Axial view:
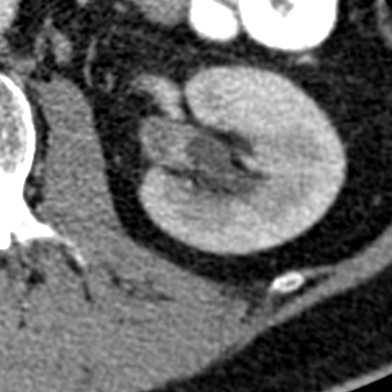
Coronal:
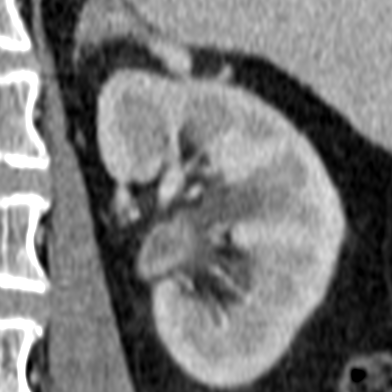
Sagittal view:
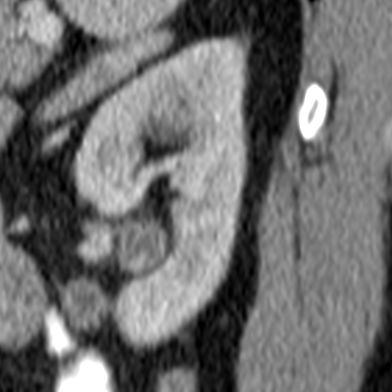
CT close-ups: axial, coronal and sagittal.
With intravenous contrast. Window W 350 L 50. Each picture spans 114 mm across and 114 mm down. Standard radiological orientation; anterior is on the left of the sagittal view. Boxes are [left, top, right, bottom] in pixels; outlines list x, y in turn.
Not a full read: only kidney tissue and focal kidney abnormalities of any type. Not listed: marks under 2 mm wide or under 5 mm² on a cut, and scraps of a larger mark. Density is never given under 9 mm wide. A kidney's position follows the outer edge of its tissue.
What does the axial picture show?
Left kidney tissue: outline [215, 67, 258, 67, 285, 75, 291, 83, 299, 86, 306, 93, 306, 96, 320, 107, 326, 118, 331, 121, 340, 141, 345, 143, 345, 154, 348, 158, 345, 185, 339, 189, 331, 208, 326, 210, 313, 228, 302, 234, 282, 240, 281, 244, 274, 248, 234, 253, 232, 251, 208, 251, 195, 245, 187, 245, 184, 240, 178, 239, 167, 231, 162, 231, 152, 216, 147, 213, 141, 200, 142, 179, 153, 170, 166, 170, 171, 175, 188, 181, 193, 189, 215, 192, 219, 195, 234, 195, 256, 184, 258, 180, 256, 154, 245, 142, 244, 135, 236, 133, 229, 128, 220, 128, 217, 125, 204, 125, 192, 113, 189, 102, 186, 99, 186, 85, 189, 79, 200, 70, 209, 70], at the level of its mid portion.
11 x 10 mm lesion in the left renal pelvis, at [148, 115, 185, 158]; mean about 50 HU, lower than the kidney tissue beside it (about 100 HU).
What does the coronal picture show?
Left kidney tissue: outline [120, 69, 142, 70, 161, 79, 217, 79, 228, 81, 238, 89, 247, 90, 255, 98, 277, 111, 296, 130, 303, 134, 316, 151, 325, 174, 331, 179, 336, 190, 339, 205, 345, 214, 347, 226, 343, 247, 339, 252, 333, 278, 324, 299, 319, 309, 309, 318, 288, 351, 281, 356, 273, 369, 269, 373, 263, 374, 257, 382, 249, 384, 245, 388, 210, 389, 203, 384, 193, 383, 188, 375, 177, 365, 169, 349, 160, 339, 153, 314, 153, 293, 156, 283, 178, 270, 185, 273, 199, 297, 203, 300, 225, 304, 235, 298, 236, 292, 243, 286, 247, 278, 249, 268, 249, 262, 244, 252, 236, 247, 233, 234, 234, 217, 242, 210, 243, 206, 243, 196, 238, 191, 243, 185, 240, 183, 218, 182, 211, 178, 204, 170, 201, 150, 198, 145, 182, 141, 178, 142, 171, 149, 166, 162, 157, 172, 151, 174, 149, 181, 119, 187, 104, 165, 100, 155, 100, 144, 97, 135, 97, 112, 100, 104, 100, 91].
Lesion in the left renal pelvis, 19 x 12 mm, at [135, 222, 193, 282].
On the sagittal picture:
Left kidney tissue: outline [206, 38, 233, 38, 245, 51, 245, 93, 241, 100, 241, 121, 245, 128, 246, 147, 245, 181, 240, 192, 229, 263, 225, 268, 217, 290, 211, 295, 201, 310, 188, 322, 182, 324, 174, 333, 168, 334, 156, 343, 136, 344, 132, 343, 119, 330, 116, 319, 116, 303, 120, 291, 129, 281, 148, 270, 157, 269, 162, 261, 170, 256, 174, 246, 176, 144, 161, 135, 157, 136, 146, 145, 136, 168, 125, 183, 111, 192, 97, 194, 91, 199, 83, 198, 76, 189, 74, 181, 75, 158, 83, 146, 89, 123, 96, 117, 104, 101, 111, 99, 132, 80, 139, 79, 146, 70, 155, 68, 166, 59, 174, 58, 182, 49, 200, 43].
16 x 14 mm lesion in the left renal pelvis, at [113, 222, 163, 274].
Axial [148, 115, 185, 158], coronal [135, 222, 193, 282] and sagittal [113, 222, 163, 274] show the same lesion: in the left renal pelvis, 16 x 13 x 16 mm (transverse x AP x craniocaudal).